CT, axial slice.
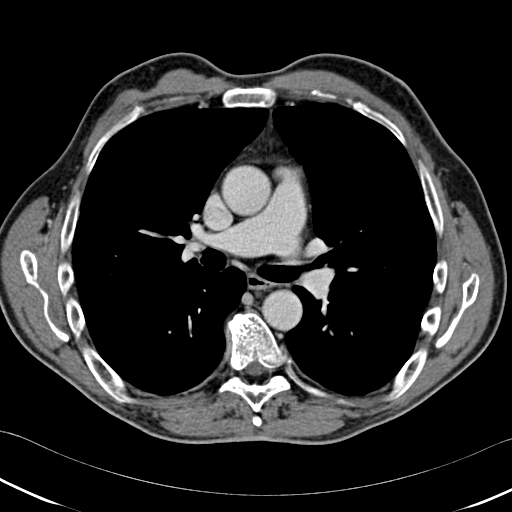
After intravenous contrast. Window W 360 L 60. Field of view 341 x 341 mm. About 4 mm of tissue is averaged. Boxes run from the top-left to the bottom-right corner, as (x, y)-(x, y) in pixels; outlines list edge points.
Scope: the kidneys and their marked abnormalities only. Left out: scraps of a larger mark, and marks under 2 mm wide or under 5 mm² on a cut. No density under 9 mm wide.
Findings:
The slice lies above the level of the kidneys, by about 14 cm; no kidney tissue is cut.